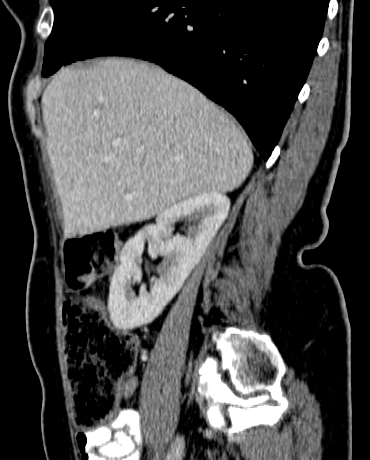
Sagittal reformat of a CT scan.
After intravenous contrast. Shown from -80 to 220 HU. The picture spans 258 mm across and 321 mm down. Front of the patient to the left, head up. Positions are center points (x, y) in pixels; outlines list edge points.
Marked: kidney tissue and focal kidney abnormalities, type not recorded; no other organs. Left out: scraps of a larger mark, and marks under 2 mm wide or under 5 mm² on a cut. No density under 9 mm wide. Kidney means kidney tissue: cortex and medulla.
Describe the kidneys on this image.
Right kidney tissue: outline (214, 190) (221, 194) (224, 194) (228, 198) (230, 201) (230, 209) (224, 222) (207, 246) (207, 249) (204, 251) (198, 262) (192, 268) (180, 288) (172, 296) (167, 305) (162, 309) (161, 313) (153, 321) (150, 323) (145, 323) (140, 327) (136, 327) (134, 329) (118, 329) (111, 320) (111, 316) (108, 310) (108, 297) (109, 289) (111, 287) (112, 276) (118, 265) (119, 259) (121, 257) (121, 252) (126, 242) (132, 237) (135, 237) (145, 226) (153, 224) (157, 220) (157, 216) (161, 211) (173, 206) (176, 202) (181, 202) (185, 198) (190, 198) (195, 194) (201, 194) (206, 191).
The right kidney shows no marked lesion here.